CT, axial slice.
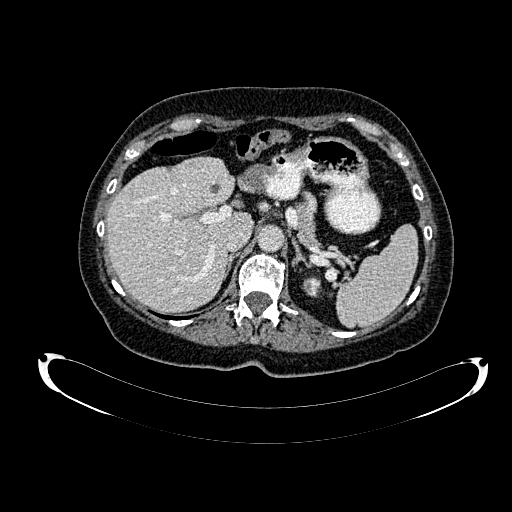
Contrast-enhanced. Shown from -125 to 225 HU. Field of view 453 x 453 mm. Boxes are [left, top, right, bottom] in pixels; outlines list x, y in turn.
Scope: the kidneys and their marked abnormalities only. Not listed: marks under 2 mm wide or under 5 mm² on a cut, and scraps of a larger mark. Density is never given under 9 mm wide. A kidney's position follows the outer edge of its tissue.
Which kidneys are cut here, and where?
The right kidney is not seen on this cut. Left kidney tissue: [302, 277, 321, 298]; the slice crosses its upper third.
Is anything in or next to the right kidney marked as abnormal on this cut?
No.
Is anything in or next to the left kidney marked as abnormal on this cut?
No. No abnormality is recorded in the left kidney on this cut.